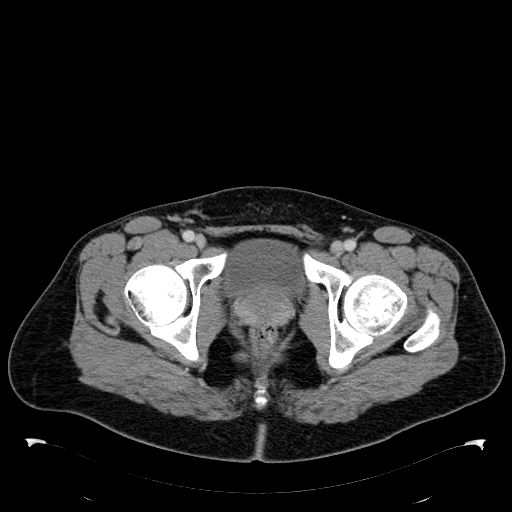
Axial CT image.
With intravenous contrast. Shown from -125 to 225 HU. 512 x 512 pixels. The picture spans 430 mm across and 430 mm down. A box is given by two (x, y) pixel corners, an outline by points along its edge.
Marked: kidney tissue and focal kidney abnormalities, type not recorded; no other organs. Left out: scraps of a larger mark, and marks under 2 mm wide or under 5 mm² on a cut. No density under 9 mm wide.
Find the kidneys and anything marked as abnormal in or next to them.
The slice lies below the level of the kidneys, by about 21 cm; no kidney tissue is cut.